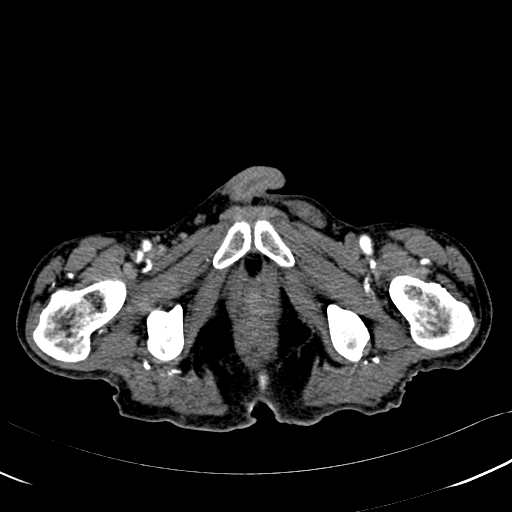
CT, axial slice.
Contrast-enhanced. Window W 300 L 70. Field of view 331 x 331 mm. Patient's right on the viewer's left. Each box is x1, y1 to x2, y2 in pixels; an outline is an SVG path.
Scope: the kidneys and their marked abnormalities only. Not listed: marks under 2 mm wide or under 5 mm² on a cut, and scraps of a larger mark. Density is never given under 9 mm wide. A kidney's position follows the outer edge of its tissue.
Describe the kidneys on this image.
No kidney is on this slice, which lies roughly 22 cm below the level of the kidneys.